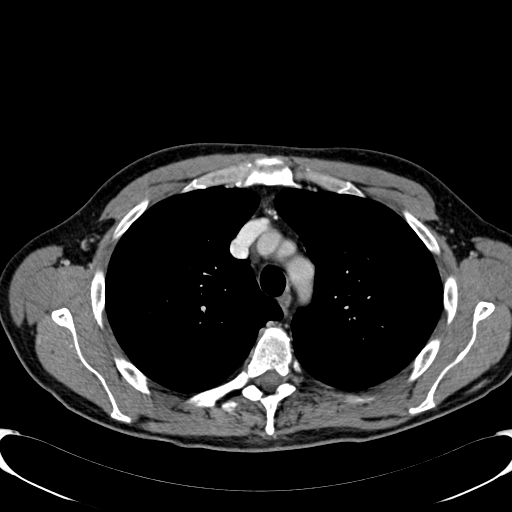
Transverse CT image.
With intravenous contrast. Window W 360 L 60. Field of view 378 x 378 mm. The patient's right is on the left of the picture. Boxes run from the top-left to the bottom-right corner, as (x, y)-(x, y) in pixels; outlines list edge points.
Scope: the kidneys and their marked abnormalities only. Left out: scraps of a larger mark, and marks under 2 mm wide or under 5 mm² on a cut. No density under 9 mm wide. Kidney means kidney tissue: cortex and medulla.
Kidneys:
This slice is roughly 22 cm above the level of the kidney and shows no kidney.